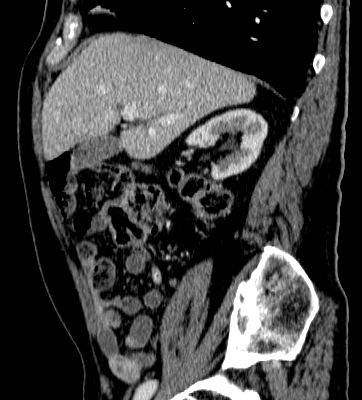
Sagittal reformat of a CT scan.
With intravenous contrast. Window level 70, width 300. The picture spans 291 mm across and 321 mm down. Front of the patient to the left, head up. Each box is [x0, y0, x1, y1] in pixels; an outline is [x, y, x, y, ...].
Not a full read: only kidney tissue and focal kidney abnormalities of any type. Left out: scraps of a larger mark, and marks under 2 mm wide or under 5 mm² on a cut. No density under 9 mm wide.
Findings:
Right kidney tissue: outline [237, 108, 247, 108, 249, 110, 252, 110, 260, 114, 267, 122, 268, 131, 265, 137, 261, 155, 244, 172, 235, 174, 224, 179, 212, 179, 213, 164, 218, 159, 226, 159, 229, 157, 231, 153, 238, 147, 238, 144, 242, 139, 242, 136, 234, 135, 231, 133, 226, 133, 222, 136, 222, 138, 218, 140, 206, 142, 204, 144, 196, 144, 194, 146, 191, 146, 191, 143, 187, 141, 196, 129, 204, 123, 212, 120, 225, 112, 235, 110].
No focal abnormality is marked in the right kidney on this image.